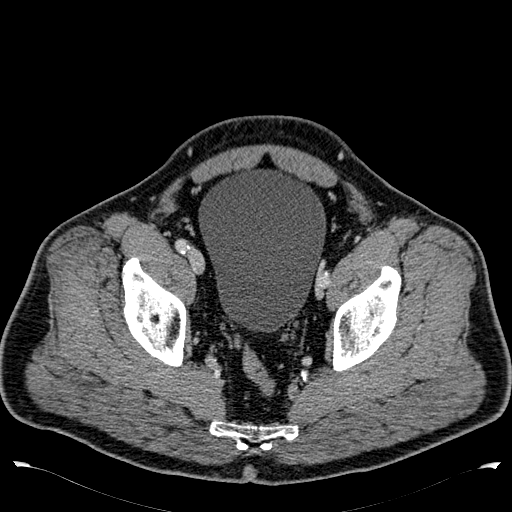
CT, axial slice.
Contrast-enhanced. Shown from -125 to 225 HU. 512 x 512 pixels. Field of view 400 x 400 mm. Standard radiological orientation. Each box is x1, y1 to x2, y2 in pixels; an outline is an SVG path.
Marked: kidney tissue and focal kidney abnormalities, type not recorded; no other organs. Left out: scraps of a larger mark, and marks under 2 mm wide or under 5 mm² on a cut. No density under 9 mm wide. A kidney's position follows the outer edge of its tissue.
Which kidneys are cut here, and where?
The slice lies below the level of the kidneys, by roughly 14 cm; no kidney tissue is cut.
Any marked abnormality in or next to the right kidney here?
No.
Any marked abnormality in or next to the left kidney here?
No.